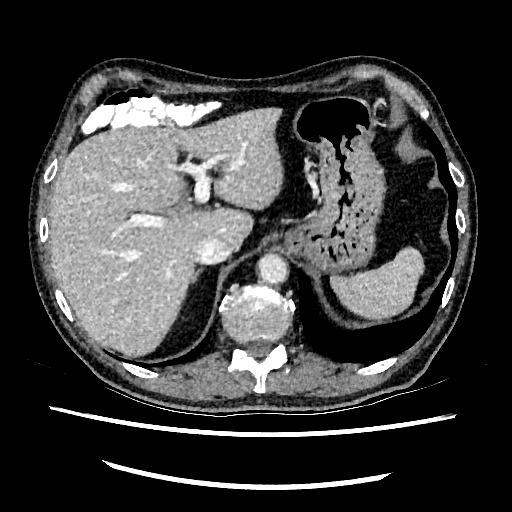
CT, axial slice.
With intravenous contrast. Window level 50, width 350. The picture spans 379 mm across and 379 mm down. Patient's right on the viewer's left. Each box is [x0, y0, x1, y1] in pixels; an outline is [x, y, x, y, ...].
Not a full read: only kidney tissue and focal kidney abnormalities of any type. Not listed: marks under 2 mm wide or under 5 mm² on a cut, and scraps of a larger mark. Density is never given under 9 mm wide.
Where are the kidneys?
This slice is about 3 cm above the level of the kidneys and shows no kidney.
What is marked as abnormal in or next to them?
None.